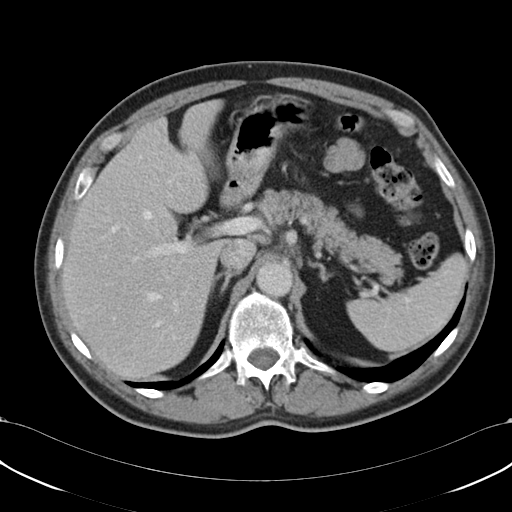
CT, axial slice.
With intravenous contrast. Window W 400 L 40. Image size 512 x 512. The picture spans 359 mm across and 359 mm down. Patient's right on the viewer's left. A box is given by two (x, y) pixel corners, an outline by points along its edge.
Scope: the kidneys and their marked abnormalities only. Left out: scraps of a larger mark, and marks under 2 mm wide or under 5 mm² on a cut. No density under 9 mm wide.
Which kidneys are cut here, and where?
No kidney is on this slice, which lies less than 3 cm above the level of the kidneys.
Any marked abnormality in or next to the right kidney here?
No.
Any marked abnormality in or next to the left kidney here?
No.